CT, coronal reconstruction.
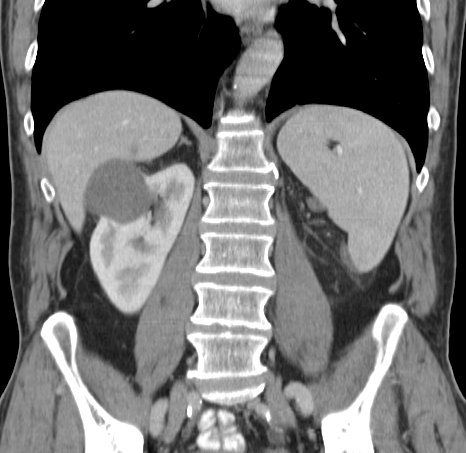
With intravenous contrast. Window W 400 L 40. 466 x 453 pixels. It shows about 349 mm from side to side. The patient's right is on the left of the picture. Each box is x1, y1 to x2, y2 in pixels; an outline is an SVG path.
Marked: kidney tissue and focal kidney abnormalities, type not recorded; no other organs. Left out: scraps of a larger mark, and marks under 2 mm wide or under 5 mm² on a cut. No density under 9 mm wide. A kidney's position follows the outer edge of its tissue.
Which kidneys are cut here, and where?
Right kidney tissue: outline M172 162L185 163L190 169L194 176L193 195L190 200L178 234L164 260L163 266L155 286L143 304V306L137 312L131 314L125 313L112 303L96 275L90 256V242L92 235L98 225L99 219L102 216H109L117 220L126 222L144 215L150 210L157 209L160 206L161 200L159 197H155L149 192L145 183V177L157 173L158 171L168 166Z. No left kidney on this image.
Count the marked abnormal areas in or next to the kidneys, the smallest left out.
One.
- Lesion of the right kidney, lateral upper third, 53 mm, outline M111 159L133 160L135 165L138 166L145 173V182L149 191L154 195V201L149 207V212L132 221L123 222L108 216H98L89 210H86L83 207L84 192L92 173L98 166Z; mean about 35 HU, lower than the kidney tissue beside it (about 125 HU).